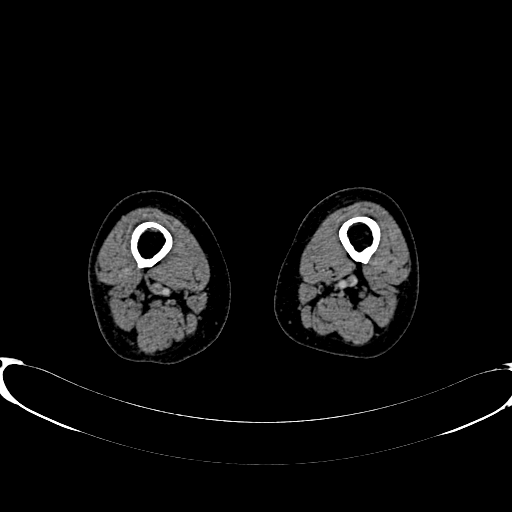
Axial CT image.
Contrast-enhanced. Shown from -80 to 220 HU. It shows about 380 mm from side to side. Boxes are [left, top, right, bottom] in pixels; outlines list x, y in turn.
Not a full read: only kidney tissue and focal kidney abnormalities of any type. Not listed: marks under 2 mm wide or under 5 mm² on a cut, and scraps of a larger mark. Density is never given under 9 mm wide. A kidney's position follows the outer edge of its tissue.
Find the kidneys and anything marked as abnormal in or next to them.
No kidney is on this slice, which lies roughly 45 cm below the level of the kidneys.